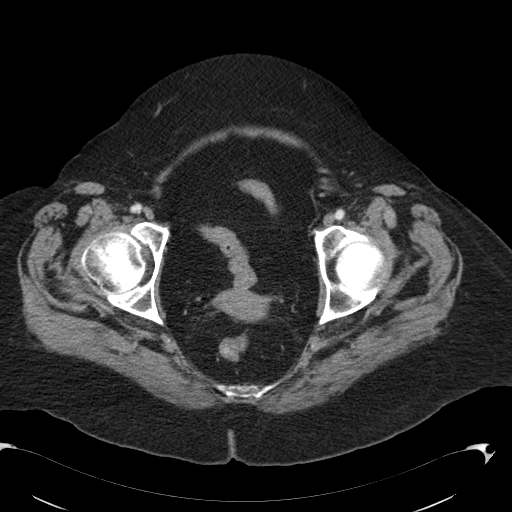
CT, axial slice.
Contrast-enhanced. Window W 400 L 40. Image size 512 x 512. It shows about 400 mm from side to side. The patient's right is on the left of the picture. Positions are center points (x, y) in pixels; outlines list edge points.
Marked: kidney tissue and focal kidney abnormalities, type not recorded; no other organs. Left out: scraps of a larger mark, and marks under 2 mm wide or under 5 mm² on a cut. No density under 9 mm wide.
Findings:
The slice lies below the level of the kidneys, by roughly 16 cm; no kidney tissue is cut.